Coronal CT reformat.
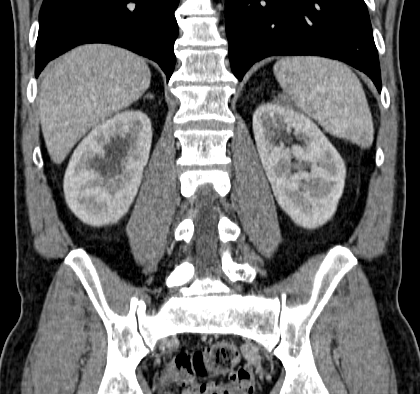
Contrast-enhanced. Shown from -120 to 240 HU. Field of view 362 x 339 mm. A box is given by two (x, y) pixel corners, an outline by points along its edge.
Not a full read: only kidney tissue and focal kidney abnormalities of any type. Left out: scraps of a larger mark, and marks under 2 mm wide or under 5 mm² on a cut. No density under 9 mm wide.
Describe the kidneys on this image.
The right renal parenchyma is at (61, 108)-(154, 228). Left kidney tissue: outline (267, 101) (274, 101) (280, 106) (285, 106) (288, 108) (291, 108) (294, 106) (294, 108) (299, 113) (303, 113) (304, 115) (309, 117) (325, 134) (325, 136) (338, 151) (345, 162) (345, 187) (340, 198) (337, 210) (331, 220) (319, 228) (303, 228) (291, 220) (290, 217) (277, 202) (272, 186) (268, 179) (266, 170) (262, 166) (257, 143) (254, 138) (253, 113) (258, 106).
The left kidney has an abnormality of 17 x 9 mm, upper pole, at (273, 95)-(293, 109); attenuation near 35 HU, hypodense to the adjacent parenchyma (115 HU).